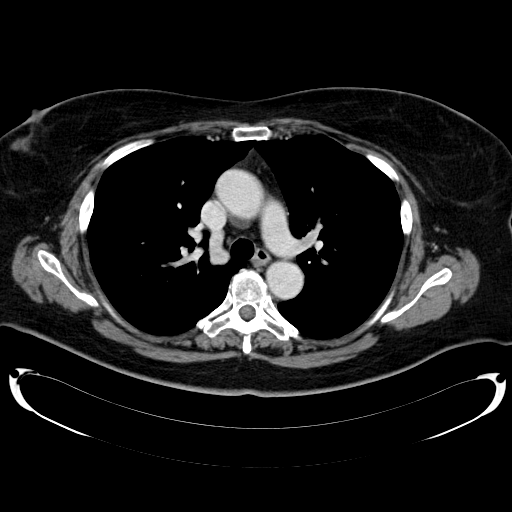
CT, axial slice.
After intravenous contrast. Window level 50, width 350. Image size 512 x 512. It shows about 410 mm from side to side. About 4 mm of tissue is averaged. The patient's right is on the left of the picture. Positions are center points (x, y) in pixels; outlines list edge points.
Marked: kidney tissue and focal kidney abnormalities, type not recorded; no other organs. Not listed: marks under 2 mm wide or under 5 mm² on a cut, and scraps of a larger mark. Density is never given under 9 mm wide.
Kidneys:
No kidney is on this slice, which lies about 22 cm above the level of the kidney.